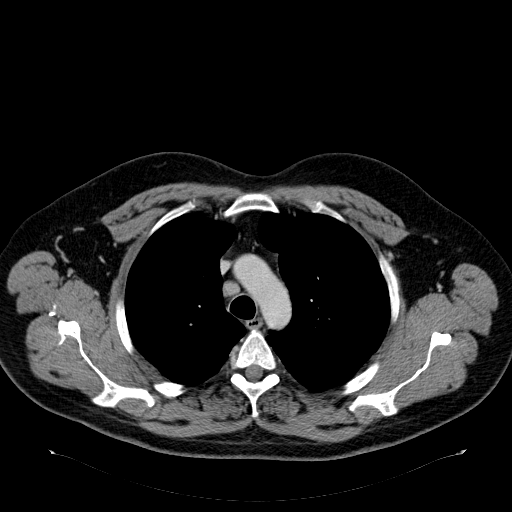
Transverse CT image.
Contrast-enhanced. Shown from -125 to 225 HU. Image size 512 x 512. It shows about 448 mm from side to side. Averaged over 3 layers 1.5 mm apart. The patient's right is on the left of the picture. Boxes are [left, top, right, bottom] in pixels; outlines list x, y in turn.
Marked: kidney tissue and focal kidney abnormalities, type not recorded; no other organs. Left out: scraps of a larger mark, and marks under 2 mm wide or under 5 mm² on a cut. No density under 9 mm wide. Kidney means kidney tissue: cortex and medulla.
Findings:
No kidney is on this slice, which lies roughly 22 cm above the level of the kidneys.